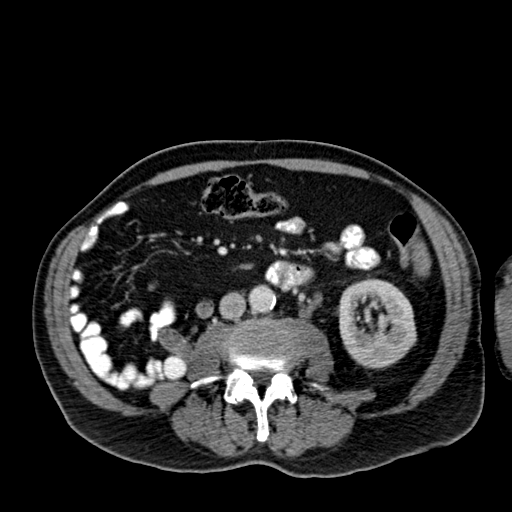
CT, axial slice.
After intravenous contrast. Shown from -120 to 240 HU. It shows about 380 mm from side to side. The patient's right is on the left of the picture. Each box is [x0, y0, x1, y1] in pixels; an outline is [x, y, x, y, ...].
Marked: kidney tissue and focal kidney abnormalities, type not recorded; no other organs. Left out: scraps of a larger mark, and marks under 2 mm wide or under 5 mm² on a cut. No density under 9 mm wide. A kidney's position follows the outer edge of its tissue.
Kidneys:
The right kidney is not seen on this cut. Left kidney tissue: [338, 278, 418, 371].
The left kidney shows no marked focal lesion here.